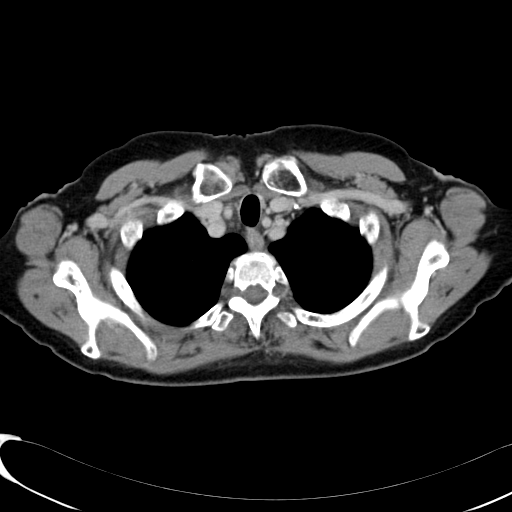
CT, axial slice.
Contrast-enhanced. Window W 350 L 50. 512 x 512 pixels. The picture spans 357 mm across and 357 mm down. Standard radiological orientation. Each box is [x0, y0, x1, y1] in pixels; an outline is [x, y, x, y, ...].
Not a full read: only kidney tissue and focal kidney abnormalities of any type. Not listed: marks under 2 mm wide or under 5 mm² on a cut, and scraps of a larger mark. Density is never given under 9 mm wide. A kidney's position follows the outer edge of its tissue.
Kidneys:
No kidney is on this slice, which lies about 24 cm above the level of the kidneys.